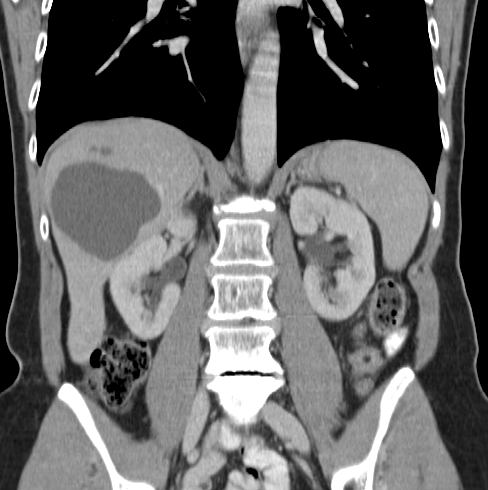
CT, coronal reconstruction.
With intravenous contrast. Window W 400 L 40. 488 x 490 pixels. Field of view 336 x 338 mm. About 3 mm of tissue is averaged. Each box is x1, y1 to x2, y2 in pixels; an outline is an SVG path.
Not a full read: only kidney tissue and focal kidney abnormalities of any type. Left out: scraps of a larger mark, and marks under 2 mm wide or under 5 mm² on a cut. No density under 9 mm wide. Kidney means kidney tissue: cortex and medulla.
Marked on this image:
Right kidney tissue: in two parts, outline M155 236H161L167 242V254L162 260V265L157 268L149 270L142 278V293L148 300L144 303V304L147 309L153 314L163 299V290L169 284L177 285L179 296L173 313L170 317V321L165 330L157 337H153L151 339H141L137 334L131 332V330L125 322L124 317L119 311V309L115 306V301L112 294L110 281L112 273L118 268L124 258L132 255L137 248H139L146 241Z and outline M179 218H191L192 219L194 223V227L192 230V235L190 237L174 235L170 232L171 227L175 221Z. Left kidney tissue: outline M301 188L316 189L336 199L349 202L364 217L367 218L369 230L373 241L374 265L376 269L374 284L364 298L361 306L352 315L341 321H331L320 315L313 309L312 304L307 295L304 275L308 266L314 264L317 267L321 268L323 272V278L321 280L320 286L323 289H337L338 283L336 270L342 269L345 266V264L350 263V244L347 236L334 233L327 225L325 218L321 215L317 217L318 226L315 233L299 234L296 231L293 227L290 217L291 200L294 192Z.
No lesion is recorded in either kidney on this cut.